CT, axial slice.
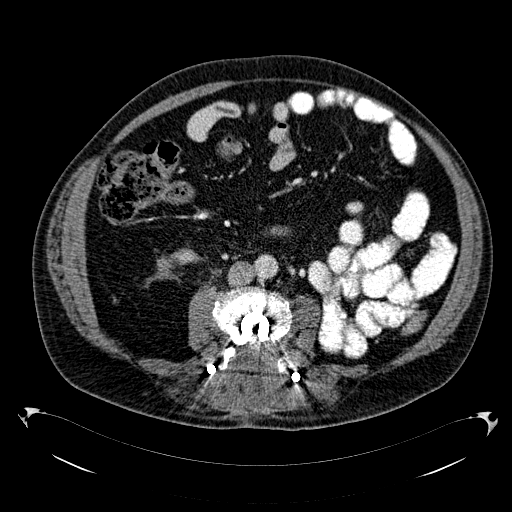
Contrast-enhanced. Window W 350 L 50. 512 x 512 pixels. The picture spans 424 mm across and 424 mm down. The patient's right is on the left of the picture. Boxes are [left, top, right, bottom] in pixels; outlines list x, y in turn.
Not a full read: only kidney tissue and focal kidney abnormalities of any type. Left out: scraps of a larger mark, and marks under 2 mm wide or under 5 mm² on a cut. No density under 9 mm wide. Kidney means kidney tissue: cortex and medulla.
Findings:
The right renal parenchyma is at [170, 247, 197, 267], cut through its lower pole. The left kidney is not seen on this cut.
The right kidney shows no marked focal lesion here.